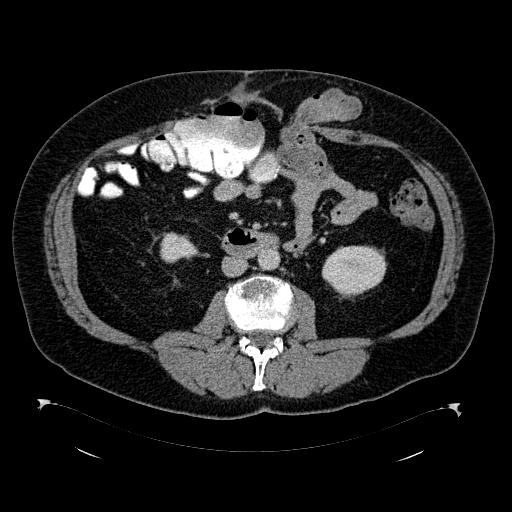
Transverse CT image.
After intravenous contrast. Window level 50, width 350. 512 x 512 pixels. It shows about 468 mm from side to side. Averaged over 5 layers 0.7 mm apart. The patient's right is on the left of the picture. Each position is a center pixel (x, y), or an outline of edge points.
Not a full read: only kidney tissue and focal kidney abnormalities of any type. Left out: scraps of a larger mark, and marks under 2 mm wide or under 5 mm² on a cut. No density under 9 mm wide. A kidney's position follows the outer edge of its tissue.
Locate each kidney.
Right kidney tissue: outline (172, 233) (181, 234) (192, 242) (196, 249) (196, 256) (190, 258) (180, 259) (173, 263) (166, 263) (161, 259) (160, 258) (160, 245) (162, 239) (166, 234); the slice crosses its lower pole. Left kidney tissue: outline (349, 246) (368, 246) (378, 251) (383, 256) (386, 262) (387, 273) (379, 286) (364, 293) (356, 295) (343, 295) (336, 292) (323, 279) (322, 268) (330, 255) (338, 249), at the level of its lower pole.
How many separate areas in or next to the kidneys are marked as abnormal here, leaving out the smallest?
None.
No focal lesion is recorded in either kidney on this cut.